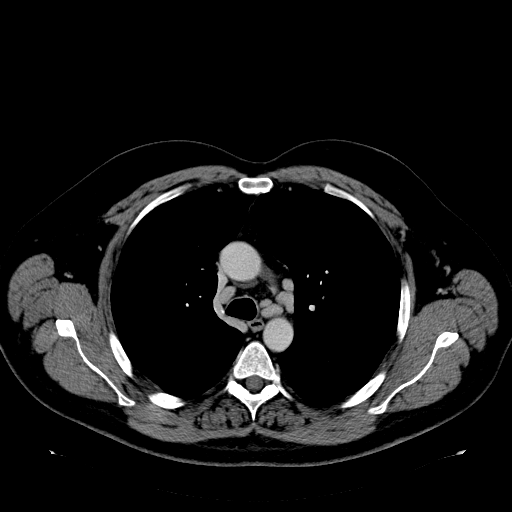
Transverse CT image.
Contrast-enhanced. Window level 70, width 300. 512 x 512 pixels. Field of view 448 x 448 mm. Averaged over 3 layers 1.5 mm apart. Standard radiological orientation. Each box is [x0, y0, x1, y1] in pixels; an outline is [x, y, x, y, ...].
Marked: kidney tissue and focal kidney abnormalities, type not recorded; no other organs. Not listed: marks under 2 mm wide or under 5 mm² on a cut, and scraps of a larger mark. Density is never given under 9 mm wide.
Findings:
The slice lies above the level of the kidneys, by about 19 cm; no kidney tissue is cut.